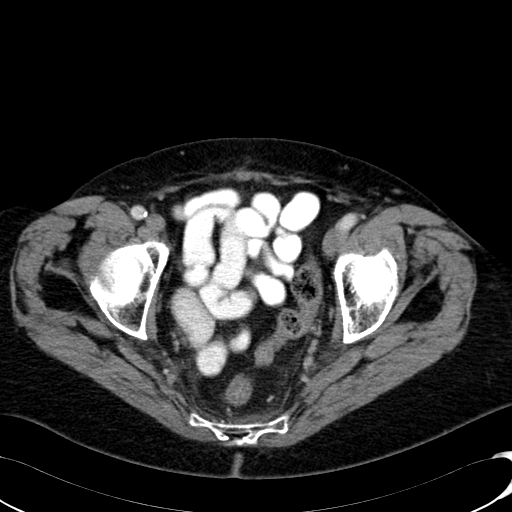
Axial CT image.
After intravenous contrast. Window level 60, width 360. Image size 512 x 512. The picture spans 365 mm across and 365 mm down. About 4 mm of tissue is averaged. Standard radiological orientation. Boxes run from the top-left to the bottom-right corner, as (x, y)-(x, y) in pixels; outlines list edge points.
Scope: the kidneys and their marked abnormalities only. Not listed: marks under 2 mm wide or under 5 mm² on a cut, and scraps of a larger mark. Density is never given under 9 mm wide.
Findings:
The slice lies below the level of the kidneys, by roughly 12 cm; no kidney tissue is cut.